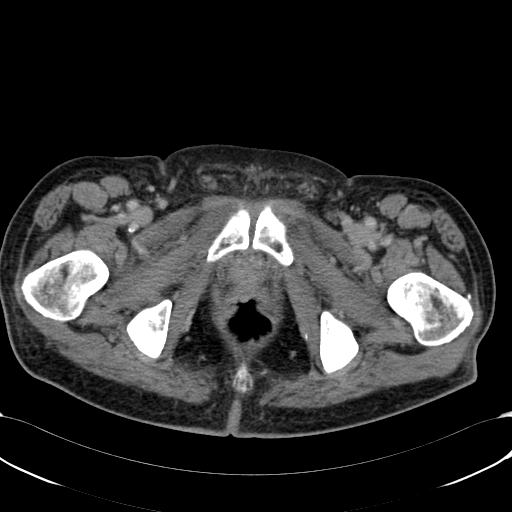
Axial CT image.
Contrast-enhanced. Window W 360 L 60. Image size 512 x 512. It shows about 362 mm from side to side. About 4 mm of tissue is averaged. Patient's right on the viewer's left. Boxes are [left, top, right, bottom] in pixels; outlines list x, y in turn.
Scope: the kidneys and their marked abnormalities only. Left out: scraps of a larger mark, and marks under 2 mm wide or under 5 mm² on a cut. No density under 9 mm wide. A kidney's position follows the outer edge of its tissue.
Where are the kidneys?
This slice is about 19 cm below the level of the kidneys and shows no kidney.
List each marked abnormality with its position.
None.